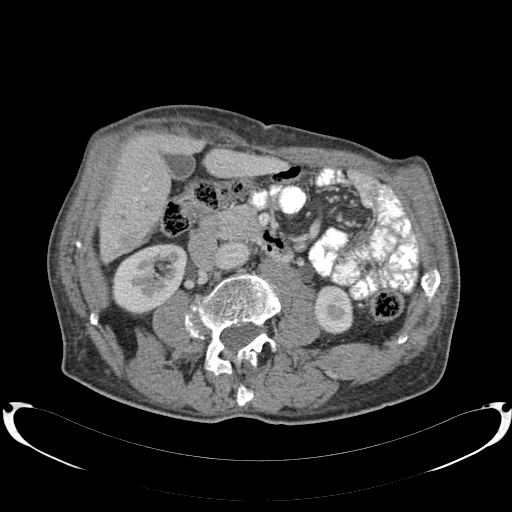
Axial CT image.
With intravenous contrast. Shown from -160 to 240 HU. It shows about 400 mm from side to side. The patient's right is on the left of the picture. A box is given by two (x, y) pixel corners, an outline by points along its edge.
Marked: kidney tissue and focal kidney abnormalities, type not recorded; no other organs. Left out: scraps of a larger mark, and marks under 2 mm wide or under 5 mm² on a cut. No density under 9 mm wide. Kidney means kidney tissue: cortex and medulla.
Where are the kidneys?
The right renal parenchyma is at (112, 242)-(189, 316), at the level of its lower third. The left renal parenchyma is at (314, 285)-(355, 335), at the level of its lower third.
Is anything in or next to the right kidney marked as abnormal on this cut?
No. The right kidney shows no marked abnormality here.
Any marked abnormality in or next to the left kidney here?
No. The left kidney shows no marked abnormality here.